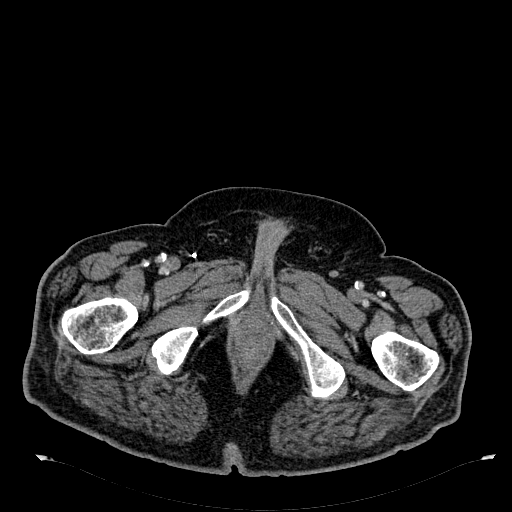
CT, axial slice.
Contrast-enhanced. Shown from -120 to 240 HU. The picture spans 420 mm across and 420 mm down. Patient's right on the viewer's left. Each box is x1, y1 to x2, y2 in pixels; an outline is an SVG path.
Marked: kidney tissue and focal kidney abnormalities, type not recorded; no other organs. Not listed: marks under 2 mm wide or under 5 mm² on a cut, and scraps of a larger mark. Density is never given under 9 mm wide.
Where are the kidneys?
The slice lies below the level of the kidneys, by about 24 cm; no kidney tissue is cut.
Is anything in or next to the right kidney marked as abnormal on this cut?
No.
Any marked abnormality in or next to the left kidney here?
No.